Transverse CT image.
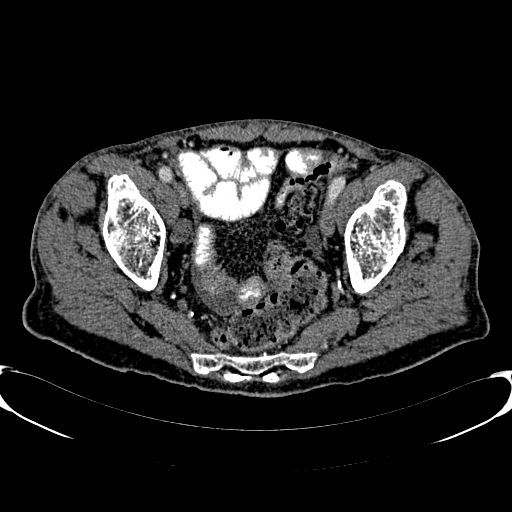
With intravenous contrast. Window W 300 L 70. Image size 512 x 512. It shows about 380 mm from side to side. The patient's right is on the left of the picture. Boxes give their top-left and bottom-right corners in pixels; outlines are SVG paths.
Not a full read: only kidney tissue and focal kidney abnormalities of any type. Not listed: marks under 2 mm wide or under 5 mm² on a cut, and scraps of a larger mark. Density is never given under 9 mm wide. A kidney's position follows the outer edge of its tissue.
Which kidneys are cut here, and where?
The slice lies below the level of the kidneys, by about 16 cm; no kidney tissue is cut.
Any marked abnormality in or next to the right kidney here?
No.
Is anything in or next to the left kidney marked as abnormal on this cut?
No.